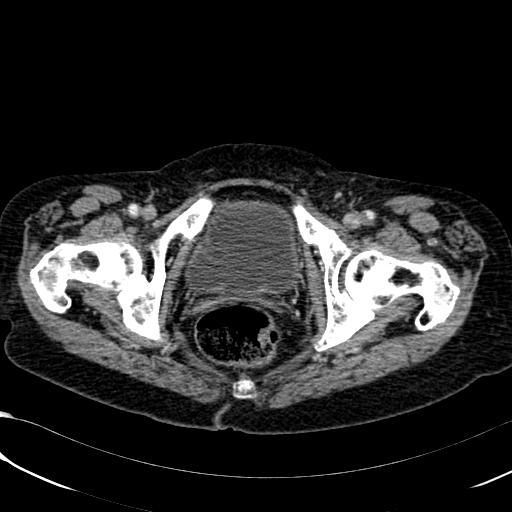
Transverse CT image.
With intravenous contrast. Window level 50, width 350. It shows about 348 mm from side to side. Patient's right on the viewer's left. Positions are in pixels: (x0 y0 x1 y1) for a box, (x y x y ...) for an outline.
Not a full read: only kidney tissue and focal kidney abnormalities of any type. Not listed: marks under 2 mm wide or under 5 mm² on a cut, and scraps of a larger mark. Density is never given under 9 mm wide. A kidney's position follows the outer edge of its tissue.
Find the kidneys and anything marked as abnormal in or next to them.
This slice is roughly 17 cm below the level of the kidneys and shows no kidney.